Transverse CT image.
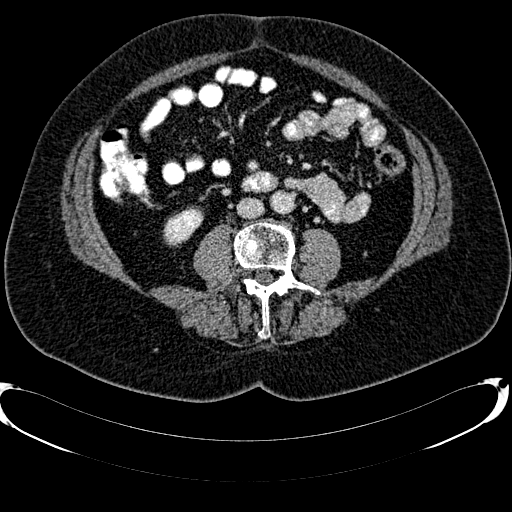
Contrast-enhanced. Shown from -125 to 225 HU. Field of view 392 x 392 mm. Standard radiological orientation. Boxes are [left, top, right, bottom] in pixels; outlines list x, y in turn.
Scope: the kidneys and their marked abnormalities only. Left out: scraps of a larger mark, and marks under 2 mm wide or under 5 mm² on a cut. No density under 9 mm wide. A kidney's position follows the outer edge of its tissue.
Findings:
The right renal parenchyma is at [164, 207, 204, 245], at the level of its lower pole. The left kidney is not seen on this cut.
The right kidney shows no marked abnormality here.